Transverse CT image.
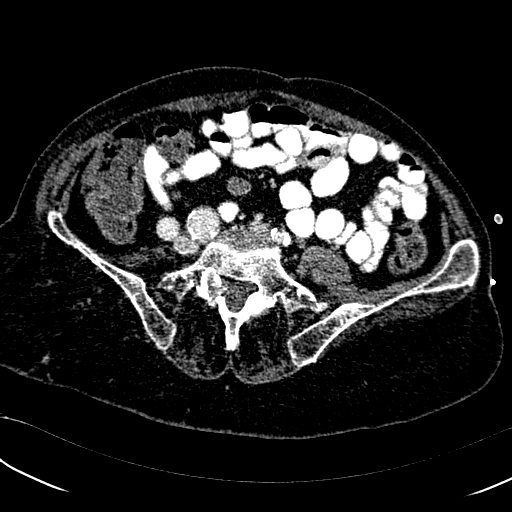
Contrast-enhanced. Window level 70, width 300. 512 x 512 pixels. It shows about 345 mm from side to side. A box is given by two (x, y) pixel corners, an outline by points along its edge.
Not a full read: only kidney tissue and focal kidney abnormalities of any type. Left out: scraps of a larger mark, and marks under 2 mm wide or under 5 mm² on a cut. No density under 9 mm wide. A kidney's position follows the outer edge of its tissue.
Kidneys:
This slice is about 6 cm below the level of the kidney and shows no kidney.